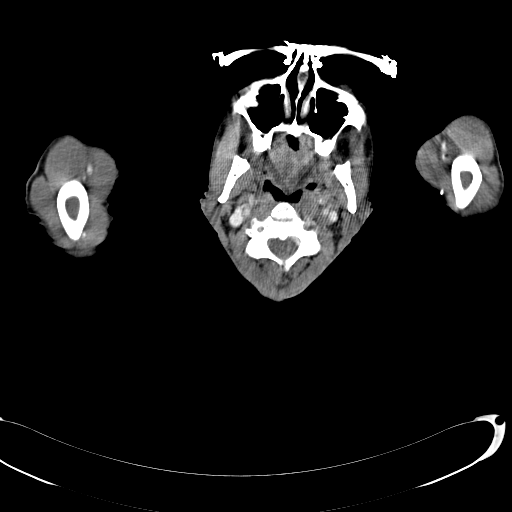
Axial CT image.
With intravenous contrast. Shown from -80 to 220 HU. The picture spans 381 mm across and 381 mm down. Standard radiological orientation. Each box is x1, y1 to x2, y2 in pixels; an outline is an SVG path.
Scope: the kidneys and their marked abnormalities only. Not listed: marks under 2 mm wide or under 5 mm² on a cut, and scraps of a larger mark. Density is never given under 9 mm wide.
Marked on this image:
The slice lies above the level of the kidney, by roughly 41 cm; no kidney tissue is cut.